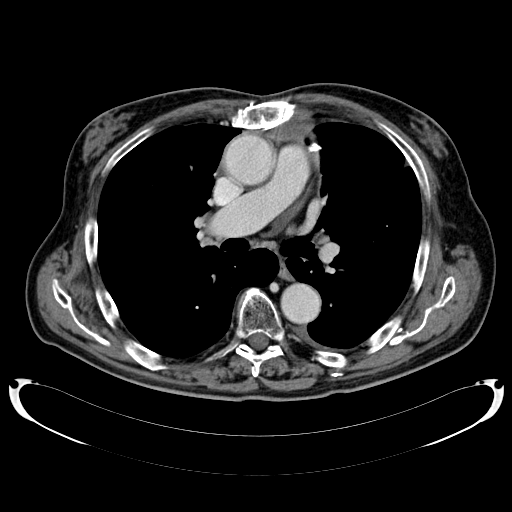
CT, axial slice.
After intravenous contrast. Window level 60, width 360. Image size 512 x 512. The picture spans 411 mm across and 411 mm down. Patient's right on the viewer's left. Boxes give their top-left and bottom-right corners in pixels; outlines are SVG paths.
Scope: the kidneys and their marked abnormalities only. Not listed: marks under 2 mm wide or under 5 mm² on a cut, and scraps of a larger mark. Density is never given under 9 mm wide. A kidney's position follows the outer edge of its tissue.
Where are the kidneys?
No kidney is on this slice, which lies roughly 15 cm above the level of the kidneys.
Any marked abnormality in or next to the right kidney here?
No.
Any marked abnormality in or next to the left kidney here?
No.